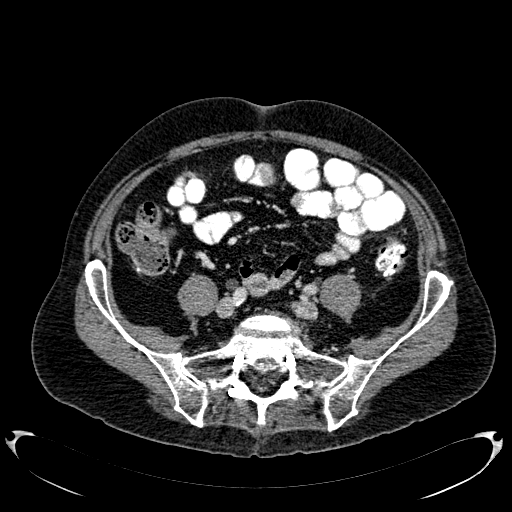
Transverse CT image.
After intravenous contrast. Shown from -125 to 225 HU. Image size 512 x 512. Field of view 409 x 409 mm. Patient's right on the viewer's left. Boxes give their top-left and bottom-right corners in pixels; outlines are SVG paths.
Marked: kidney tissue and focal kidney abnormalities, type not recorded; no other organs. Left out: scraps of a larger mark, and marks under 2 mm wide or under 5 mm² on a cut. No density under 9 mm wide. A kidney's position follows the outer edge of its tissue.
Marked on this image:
The slice lies below the level of the kidneys, by roughly 7 cm; no kidney tissue is cut.